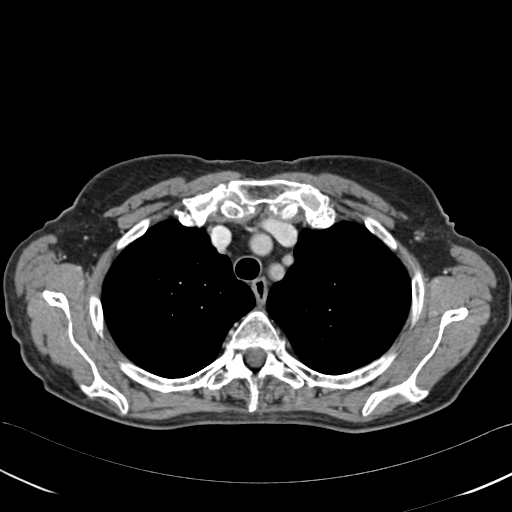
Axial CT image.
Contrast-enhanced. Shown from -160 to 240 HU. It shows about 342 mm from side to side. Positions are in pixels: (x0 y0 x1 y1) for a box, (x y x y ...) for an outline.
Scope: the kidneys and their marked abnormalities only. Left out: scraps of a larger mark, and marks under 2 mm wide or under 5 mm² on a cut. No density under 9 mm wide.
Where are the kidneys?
The slice lies above the level of the kidneys, by about 22 cm; no kidney tissue is cut.
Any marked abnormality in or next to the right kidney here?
No.
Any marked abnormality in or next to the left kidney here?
No.